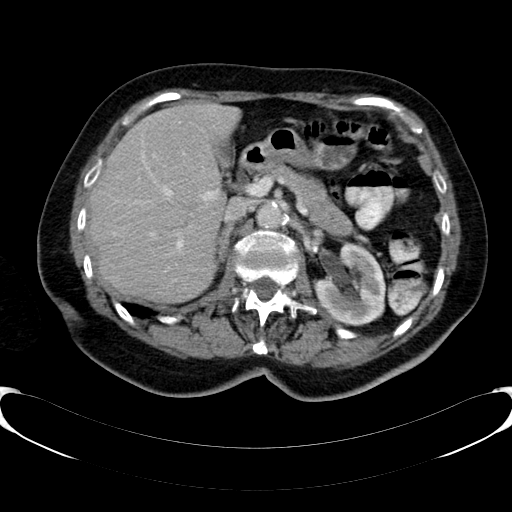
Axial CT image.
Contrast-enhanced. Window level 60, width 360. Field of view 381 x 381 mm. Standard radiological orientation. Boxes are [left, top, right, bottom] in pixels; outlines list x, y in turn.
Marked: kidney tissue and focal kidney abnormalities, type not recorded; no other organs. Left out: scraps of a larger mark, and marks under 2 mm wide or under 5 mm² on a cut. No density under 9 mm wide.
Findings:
The right kidney is not seen on this cut. Left kidney [314, 242, 388, 327], cut through its middle third.
The left kidney shows no marked lesion here.